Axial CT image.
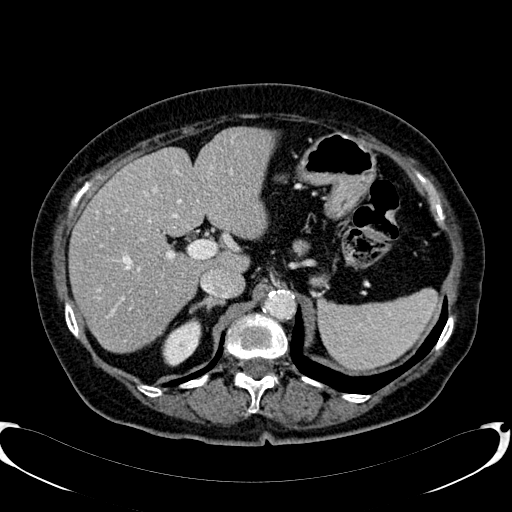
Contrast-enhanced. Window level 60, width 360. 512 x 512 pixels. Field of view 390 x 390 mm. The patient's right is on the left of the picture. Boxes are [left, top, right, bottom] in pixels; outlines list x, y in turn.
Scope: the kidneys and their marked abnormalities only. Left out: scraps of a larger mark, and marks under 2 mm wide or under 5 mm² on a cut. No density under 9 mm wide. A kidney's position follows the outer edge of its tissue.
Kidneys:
Right kidney tissue: outline [190, 322, 197, 322, 200, 324, 201, 328, 200, 339, 198, 340, 196, 351, 179, 364, 176, 365, 168, 364, 164, 360, 163, 356, 163, 347, 165, 340, 173, 331, 178, 330, 180, 327], at the level of its upper pole. No left kidney on this image.
No focal abnormality is marked in the right kidney on this image.